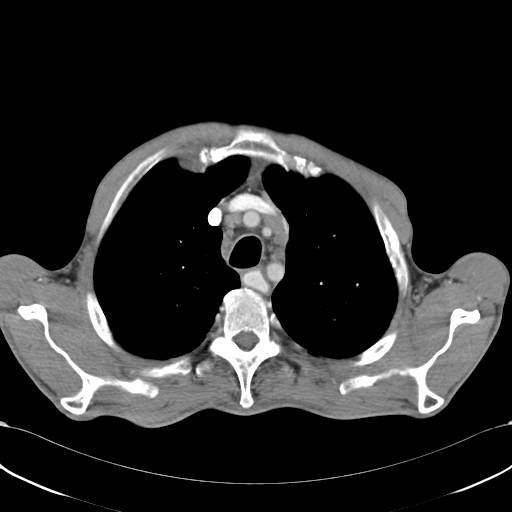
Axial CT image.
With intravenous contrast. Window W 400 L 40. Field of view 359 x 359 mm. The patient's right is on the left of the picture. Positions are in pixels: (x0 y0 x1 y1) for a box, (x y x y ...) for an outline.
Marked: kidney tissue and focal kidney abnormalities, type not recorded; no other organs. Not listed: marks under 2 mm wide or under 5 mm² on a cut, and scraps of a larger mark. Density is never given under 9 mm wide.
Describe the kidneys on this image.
No kidney is on this slice, which lies about 26 cm above the level of the kidney.